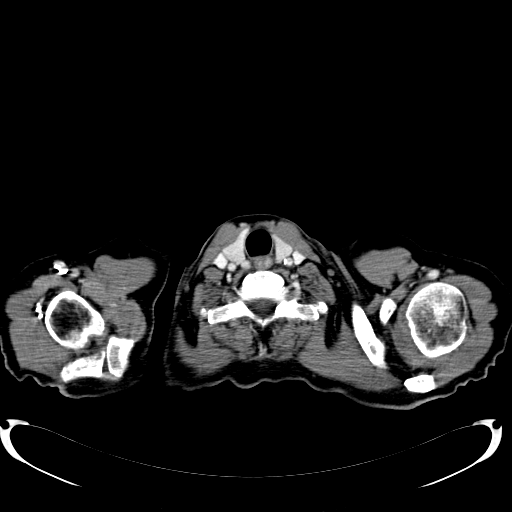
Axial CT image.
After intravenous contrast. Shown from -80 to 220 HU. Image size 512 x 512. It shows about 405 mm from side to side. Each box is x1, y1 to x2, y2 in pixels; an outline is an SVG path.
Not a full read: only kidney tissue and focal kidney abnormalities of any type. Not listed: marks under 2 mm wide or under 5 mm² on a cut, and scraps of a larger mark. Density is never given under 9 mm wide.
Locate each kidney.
No kidney is on this slice, which lies roughly 31 cm above the level of the kidney.
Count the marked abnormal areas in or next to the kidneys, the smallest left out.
None.